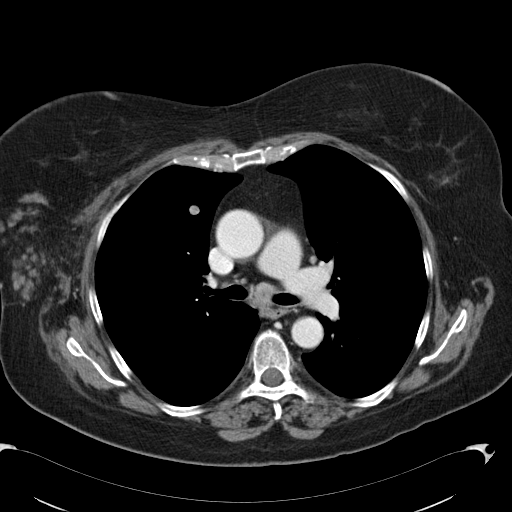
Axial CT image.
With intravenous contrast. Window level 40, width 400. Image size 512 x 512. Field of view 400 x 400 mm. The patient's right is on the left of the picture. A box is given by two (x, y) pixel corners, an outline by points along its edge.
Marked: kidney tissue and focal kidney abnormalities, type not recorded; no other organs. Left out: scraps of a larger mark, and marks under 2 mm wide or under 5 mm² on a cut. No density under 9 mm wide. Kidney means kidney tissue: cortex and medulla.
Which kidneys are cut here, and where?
The slice lies above the level of the kidneys, by about 14 cm; no kidney tissue is cut.
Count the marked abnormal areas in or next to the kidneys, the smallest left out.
None.